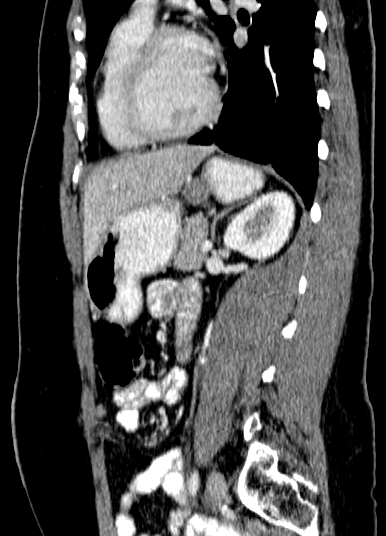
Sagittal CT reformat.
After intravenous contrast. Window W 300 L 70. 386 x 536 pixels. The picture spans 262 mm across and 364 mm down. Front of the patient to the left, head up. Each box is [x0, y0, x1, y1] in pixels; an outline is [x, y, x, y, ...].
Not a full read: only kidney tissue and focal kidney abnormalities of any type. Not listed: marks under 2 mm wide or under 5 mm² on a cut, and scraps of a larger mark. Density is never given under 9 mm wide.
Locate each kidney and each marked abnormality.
Left kidney [223, 190, 295, 260].
The left kidney shows no marked lesion here.